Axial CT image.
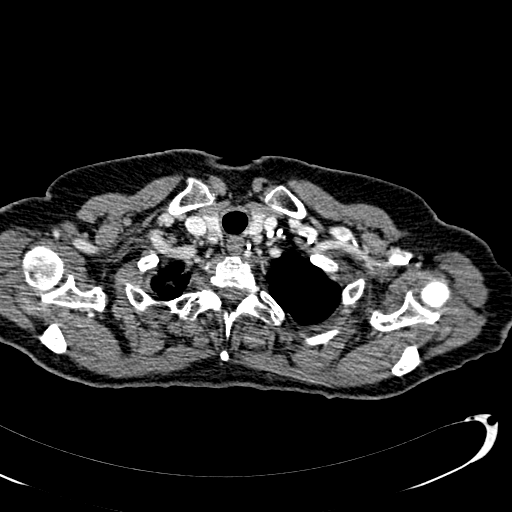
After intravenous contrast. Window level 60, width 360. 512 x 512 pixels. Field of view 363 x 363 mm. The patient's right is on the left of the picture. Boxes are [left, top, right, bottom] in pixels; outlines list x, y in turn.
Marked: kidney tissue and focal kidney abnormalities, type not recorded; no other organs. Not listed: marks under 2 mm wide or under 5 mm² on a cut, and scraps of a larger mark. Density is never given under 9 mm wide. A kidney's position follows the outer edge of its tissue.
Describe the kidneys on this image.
No kidney is on this slice, which lies about 25 cm above the level of the kidneys.